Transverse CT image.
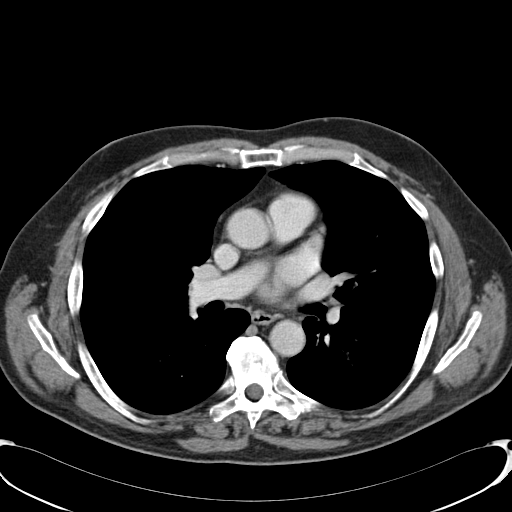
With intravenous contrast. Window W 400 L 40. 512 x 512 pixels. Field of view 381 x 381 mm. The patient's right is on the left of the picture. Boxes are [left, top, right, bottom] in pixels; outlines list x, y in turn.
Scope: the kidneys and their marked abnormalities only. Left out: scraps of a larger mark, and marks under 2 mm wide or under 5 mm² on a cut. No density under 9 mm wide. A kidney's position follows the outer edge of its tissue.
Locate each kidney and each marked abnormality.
The slice lies above the level of the kidneys, by about 17 cm; no kidney tissue is cut.